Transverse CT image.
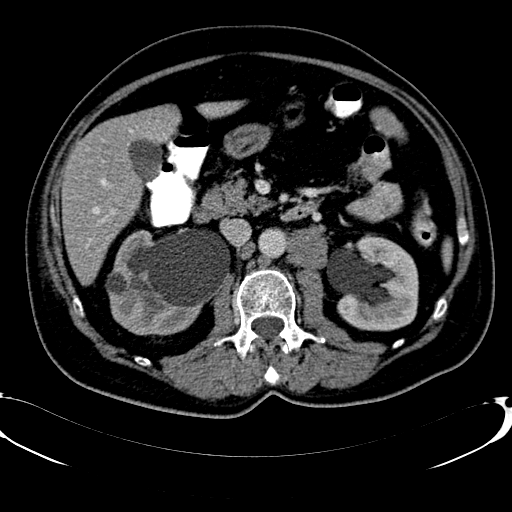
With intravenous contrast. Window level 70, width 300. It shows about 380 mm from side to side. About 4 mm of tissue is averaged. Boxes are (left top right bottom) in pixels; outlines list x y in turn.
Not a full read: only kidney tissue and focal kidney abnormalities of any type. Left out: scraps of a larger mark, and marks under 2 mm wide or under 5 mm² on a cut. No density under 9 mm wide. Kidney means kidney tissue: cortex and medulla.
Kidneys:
Right kidney tissue: outline (140 230 147 230 151 234 154 244 136 254 128 266 132 272 136 287 141 297 150 305 159 308 164 308 167 306 199 306 200 308 194 321 187 328 180 330 178 332 166 335 136 335 118 325 112 317 108 292 114 292 118 295 121 295 122 292 125 292 127 289 127 282 124 280 124 277 119 273 113 273 112 270 115 265 121 245 131 234 138 232), at the level of its mid portion. The left renal parenchyma is at (336 234 421 332), cut through its mid portion.
18 mm lesion of the right kidney, anterolateral part, at (104 271 128 296); attenuation near 5 HU, near water density.
The left kidney shows no marked lesion here.